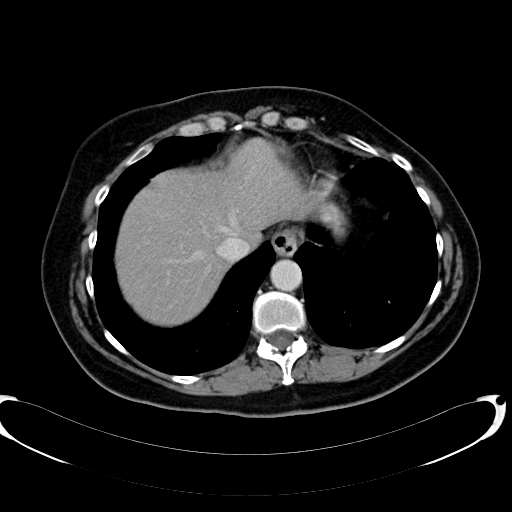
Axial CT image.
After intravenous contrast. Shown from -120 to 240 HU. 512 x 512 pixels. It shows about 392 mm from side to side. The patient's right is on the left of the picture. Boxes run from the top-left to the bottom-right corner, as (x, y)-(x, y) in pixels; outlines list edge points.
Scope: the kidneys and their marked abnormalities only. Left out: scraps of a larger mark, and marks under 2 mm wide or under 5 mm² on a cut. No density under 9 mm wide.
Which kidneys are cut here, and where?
The slice lies above the level of the kidneys, by about 3 cm; no kidney tissue is cut.
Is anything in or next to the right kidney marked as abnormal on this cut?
No.
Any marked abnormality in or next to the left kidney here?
No.